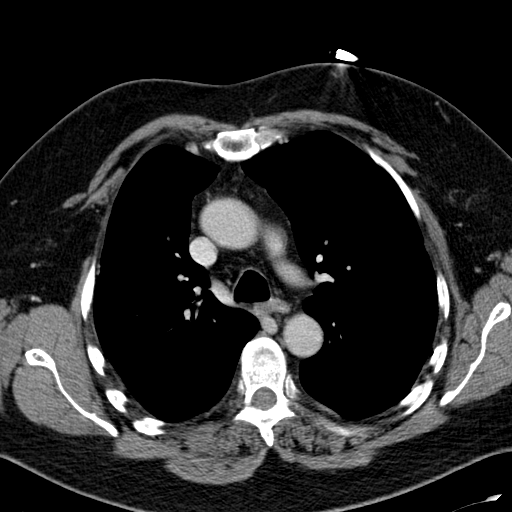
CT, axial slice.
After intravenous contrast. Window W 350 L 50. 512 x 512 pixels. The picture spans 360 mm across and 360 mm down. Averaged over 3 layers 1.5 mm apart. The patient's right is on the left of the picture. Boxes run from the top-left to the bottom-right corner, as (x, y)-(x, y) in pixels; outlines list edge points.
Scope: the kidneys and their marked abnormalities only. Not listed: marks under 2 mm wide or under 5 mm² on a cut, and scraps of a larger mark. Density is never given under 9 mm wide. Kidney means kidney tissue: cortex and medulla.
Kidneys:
This slice is roughly 18 cm above the level of the kidneys and shows no kidney.